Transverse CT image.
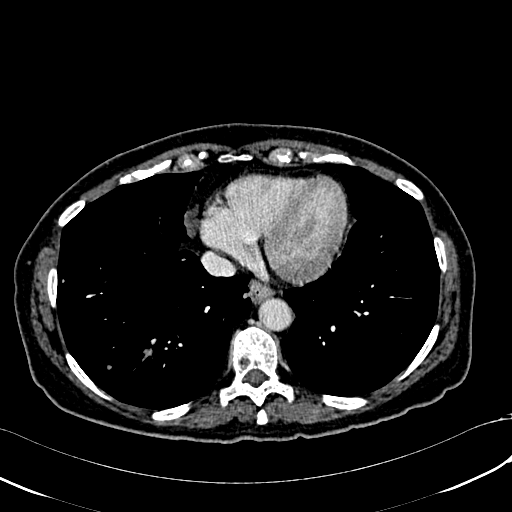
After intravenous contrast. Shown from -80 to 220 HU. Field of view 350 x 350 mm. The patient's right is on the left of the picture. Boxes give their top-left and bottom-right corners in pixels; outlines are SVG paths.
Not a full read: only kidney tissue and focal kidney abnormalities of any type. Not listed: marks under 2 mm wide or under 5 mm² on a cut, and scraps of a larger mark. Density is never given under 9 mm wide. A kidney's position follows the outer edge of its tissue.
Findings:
No kidney is on this slice, which lies about 7 cm above the level of the kidneys.